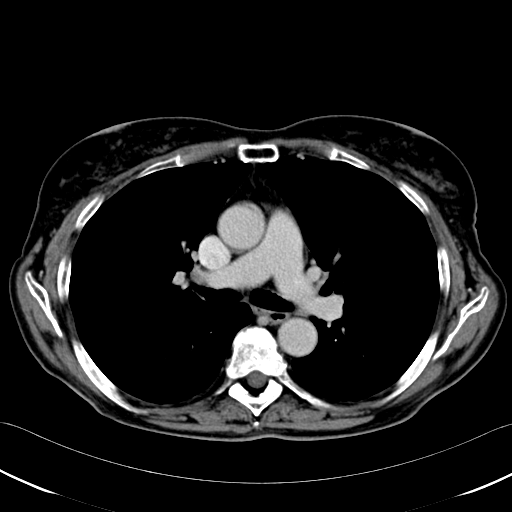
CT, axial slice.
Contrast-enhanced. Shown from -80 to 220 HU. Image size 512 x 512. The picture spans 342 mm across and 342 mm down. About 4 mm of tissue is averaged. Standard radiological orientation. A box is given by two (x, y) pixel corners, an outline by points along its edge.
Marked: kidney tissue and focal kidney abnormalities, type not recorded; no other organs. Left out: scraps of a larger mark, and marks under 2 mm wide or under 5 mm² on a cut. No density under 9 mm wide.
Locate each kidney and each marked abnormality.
No kidney is on this slice, which lies about 16 cm above the level of the kidneys.